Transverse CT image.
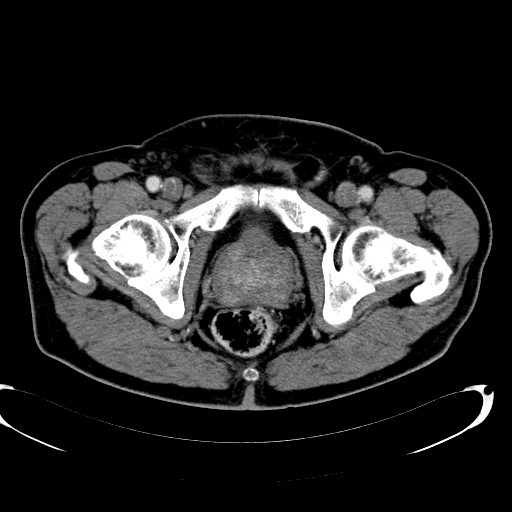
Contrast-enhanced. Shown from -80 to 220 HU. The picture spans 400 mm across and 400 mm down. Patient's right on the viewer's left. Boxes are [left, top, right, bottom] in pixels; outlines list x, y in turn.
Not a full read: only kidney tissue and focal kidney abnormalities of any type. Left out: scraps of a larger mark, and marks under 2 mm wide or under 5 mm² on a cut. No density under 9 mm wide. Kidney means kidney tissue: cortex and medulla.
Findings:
This slice is roughly 18 cm below the level of the kidney and shows no kidney.